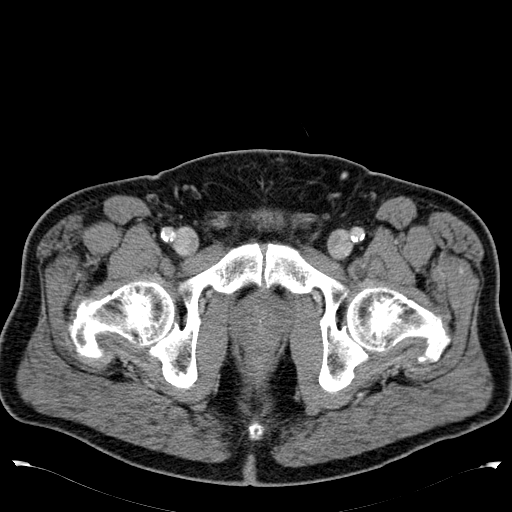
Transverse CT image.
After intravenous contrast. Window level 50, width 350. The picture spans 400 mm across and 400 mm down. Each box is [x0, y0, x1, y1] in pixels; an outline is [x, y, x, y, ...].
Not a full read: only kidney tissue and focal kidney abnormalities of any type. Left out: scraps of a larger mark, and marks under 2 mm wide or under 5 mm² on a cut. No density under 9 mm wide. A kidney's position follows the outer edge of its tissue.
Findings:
The slice lies below the level of the kidneys, by about 19 cm; no kidney tissue is cut.